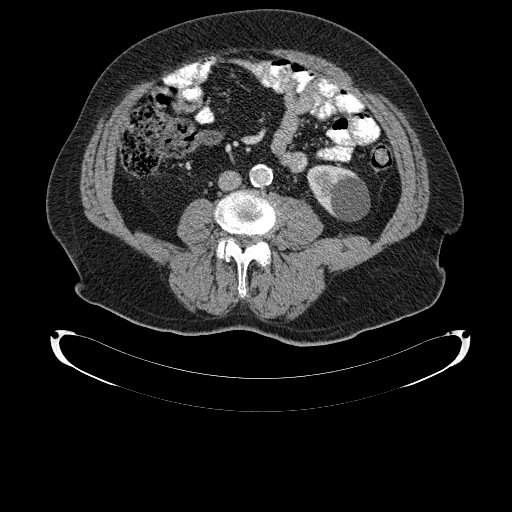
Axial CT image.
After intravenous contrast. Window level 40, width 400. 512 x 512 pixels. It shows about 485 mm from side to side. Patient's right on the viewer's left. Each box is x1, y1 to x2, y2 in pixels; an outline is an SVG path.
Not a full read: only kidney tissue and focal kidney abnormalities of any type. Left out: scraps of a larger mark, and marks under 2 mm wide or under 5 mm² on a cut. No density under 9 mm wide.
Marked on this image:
This cut lies at the very end of the right kidney. Left kidney tissue: outline M317 166H333L342 168L356 175V177H348L342 180L331 190L330 192L331 207L336 216L319 202L308 183V172L312 168Z, at the level of its lower pole.
Focal lesion of the left kidney, posterolateral part, 43 by 41 mm, outline M347 177L360 178L366 185L370 199L369 212L364 217L356 221L341 220L337 217L331 208V189L338 182Z; about 5 HU inside, close to water in density.